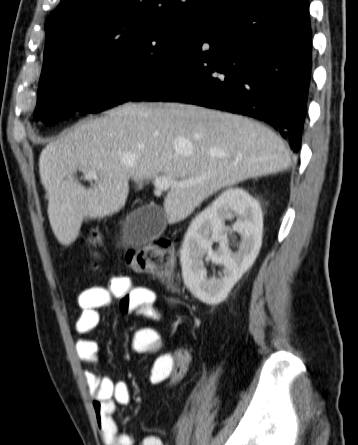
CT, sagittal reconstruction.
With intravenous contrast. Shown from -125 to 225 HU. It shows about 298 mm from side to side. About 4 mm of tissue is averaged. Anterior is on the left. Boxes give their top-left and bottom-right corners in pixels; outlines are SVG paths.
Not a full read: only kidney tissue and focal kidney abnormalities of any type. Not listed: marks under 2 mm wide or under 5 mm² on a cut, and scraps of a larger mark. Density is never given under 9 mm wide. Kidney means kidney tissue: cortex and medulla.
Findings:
Right kidney tissue: x1=178 y1=187 x2=265 y2=308.